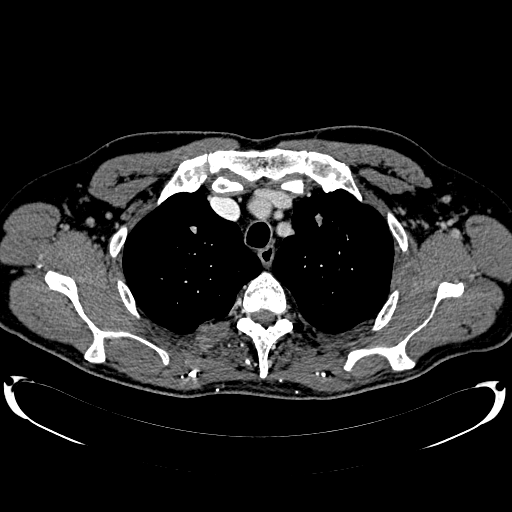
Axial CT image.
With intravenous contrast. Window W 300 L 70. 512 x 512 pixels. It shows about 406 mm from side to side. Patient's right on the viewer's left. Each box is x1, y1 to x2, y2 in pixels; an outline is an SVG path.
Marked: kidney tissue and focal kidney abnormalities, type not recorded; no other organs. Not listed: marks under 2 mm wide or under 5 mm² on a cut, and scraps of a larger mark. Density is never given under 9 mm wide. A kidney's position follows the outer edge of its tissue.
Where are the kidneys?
This slice is roughly 25 cm above the level of the kidneys and shows no kidney.
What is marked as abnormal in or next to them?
None.